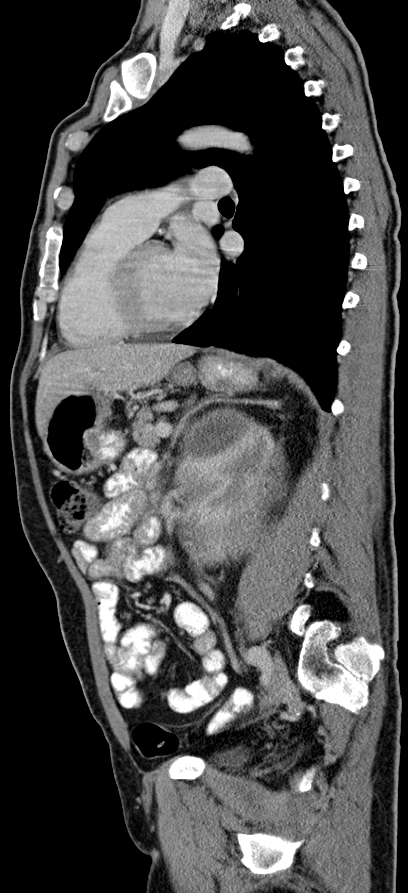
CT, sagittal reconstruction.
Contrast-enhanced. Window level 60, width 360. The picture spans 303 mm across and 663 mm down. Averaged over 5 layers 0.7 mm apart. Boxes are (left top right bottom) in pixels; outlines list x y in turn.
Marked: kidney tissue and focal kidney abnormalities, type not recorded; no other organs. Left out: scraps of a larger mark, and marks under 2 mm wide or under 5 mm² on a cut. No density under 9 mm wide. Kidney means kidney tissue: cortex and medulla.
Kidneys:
Left kidney tissue: outline (246 418 259 423 285 456 286 481 288 490 269 505 266 523 259 538 251 544 243 554 230 565 224 567 212 567 201 556 193 553 189 549 191 525 178 514 172 505 177 491 177 489 173 481 175 461 180 455 184 455 191 459 203 458 225 449 247 431 248 430 244 422 244 419).
| Finding | Site and notes | Size | Density | Location |
|---|---|---|---|---|
| focal abnormality, left kidney | anterior part | 52 by 27 mm | mean about 25 HU, hypodense to the adjacent parenchyma (95 HU) | outline (229 411 239 413 243 417 248 431 231 446 220 452 209 455 205 458 186 458 184 456 186 442 193 427 202 423 217 413) |